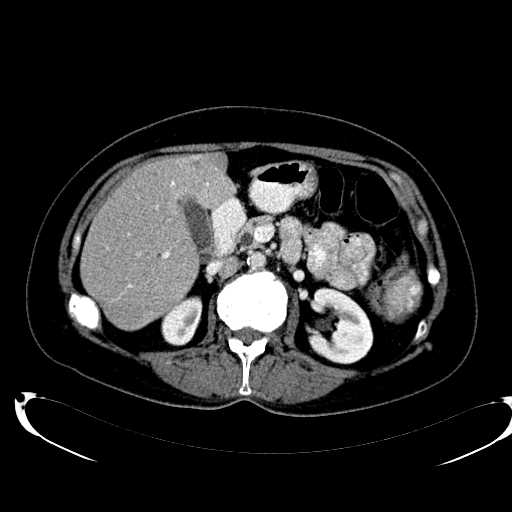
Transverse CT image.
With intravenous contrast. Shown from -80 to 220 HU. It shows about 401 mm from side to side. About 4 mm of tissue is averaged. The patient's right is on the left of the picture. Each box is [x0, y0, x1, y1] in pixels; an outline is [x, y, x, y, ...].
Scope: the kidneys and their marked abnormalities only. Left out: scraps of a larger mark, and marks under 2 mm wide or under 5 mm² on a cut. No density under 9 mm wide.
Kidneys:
Right kidney tissue: outline [188, 299, 200, 299, 201, 317, 199, 319, 199, 322, 193, 333, 192, 338, 184, 344, 175, 345, 164, 338, 162, 324, 169, 313], at the level of its upper pole. Left kidney tissue: outline [317, 289, 333, 289, 344, 293, 353, 302, 355, 302, 361, 307, 368, 322, 370, 322, 370, 327, 373, 333, 373, 344, 370, 348, 370, 351, 368, 349, 358, 361, 348, 364, 337, 363, 331, 359, 321, 356, 311, 346, 311, 337, 313, 335, 322, 336, 329, 341, 333, 340, 334, 334, 337, 331, 337, 325, 340, 321, 339, 315, 335, 309, 316, 302, 315, 293, 319, 291], at the level of its interpolar region.
No focal abnormality is marked in either kidney on this image.